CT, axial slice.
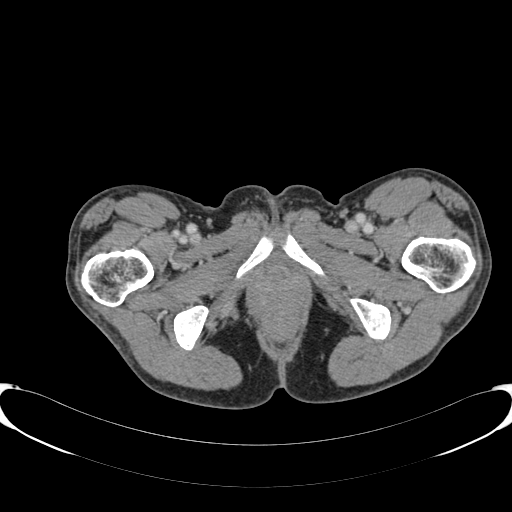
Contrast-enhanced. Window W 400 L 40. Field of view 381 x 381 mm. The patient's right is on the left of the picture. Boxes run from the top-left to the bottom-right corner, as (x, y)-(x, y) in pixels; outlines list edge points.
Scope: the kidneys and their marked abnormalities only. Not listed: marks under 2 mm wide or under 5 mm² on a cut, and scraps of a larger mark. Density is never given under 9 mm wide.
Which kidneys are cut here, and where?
No kidney is on this slice, which lies about 17 cm below the level of the kidneys.
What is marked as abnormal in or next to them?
None.